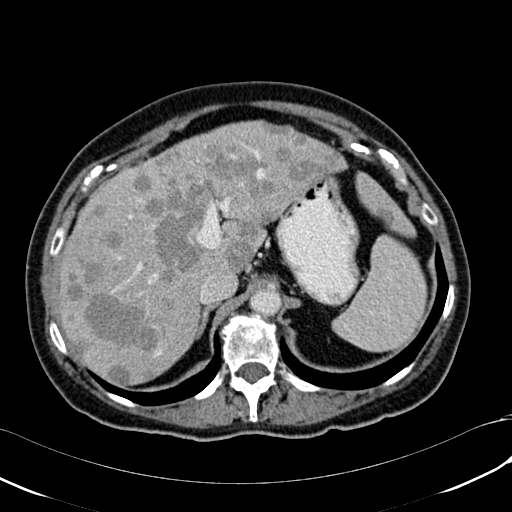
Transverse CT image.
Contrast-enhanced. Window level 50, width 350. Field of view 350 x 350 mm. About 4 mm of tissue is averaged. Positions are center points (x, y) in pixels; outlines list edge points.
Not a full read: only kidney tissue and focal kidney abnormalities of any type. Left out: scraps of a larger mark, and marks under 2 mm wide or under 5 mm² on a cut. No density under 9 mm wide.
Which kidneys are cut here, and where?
This slice is less than 3 cm above the level of the kidneys and shows no kidney.
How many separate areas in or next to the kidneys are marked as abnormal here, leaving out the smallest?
None.